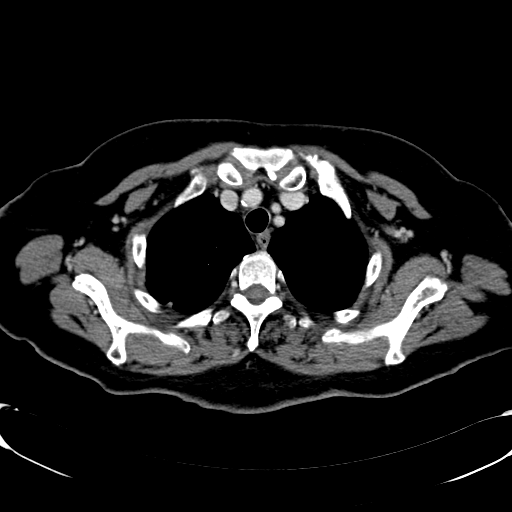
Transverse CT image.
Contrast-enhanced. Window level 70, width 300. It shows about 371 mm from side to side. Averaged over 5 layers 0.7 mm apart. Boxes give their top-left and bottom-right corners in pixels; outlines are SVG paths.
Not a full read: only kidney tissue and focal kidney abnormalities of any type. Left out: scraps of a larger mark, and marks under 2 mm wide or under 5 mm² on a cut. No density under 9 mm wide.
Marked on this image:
No kidney is on this slice, which lies about 21 cm above the level of the kidneys.